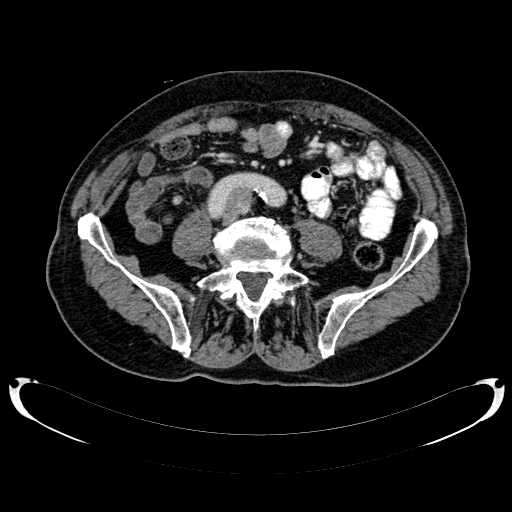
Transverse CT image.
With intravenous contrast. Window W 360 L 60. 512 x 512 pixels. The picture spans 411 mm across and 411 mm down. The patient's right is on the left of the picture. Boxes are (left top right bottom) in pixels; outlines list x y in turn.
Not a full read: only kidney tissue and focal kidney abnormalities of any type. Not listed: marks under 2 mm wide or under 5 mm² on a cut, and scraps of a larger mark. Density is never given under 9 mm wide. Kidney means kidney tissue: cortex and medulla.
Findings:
The slice lies below the level of the kidneys, by about 3 cm; no kidney tissue is cut.